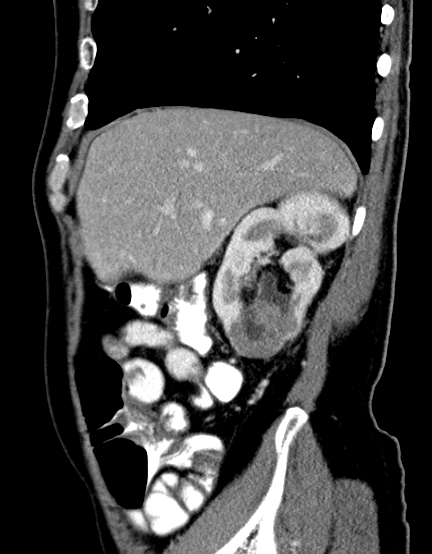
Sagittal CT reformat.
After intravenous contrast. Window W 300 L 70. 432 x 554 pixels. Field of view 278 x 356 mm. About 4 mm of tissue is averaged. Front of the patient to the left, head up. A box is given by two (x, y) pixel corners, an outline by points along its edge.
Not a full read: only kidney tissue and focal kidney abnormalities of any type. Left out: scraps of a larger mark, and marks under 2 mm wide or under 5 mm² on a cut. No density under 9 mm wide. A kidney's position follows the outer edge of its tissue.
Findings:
Right kidney tissue: outline (306, 193) (325, 195) (337, 202) (348, 214) (350, 229) (345, 241) (341, 245) (318, 257) (319, 265) (323, 271) (323, 279) (311, 304) (302, 317) (302, 327) (299, 328) (296, 318) (293, 314) (293, 310) (298, 304) (295, 301) (292, 301) (286, 306) (278, 306) (267, 303) (264, 308) (258, 308) (252, 313) (250, 311) (242, 311) (240, 320) (231, 325) (229, 327) (230, 330) (226, 333) (218, 314) (212, 306) (212, 289) (214, 286) (215, 278) (225, 258) (226, 250) (231, 244) (241, 221) (250, 213) (259, 208) (280, 207) (287, 198).
51 mm focal lesion of the right kidney, outline (290, 301) (298, 302) (293, 312) (296, 316) (297, 323) (299, 325) (299, 331) (294, 337) (289, 339) (274, 356) (269, 360) (260, 358) (247, 358) (241, 354) (238, 354) (235, 351) (228, 337) (229, 326) (239, 320) (241, 311) (249, 310) (252, 313) (257, 308) (263, 308) (266, 303) (284, 306); average density 55 HU, lower than the kidney tissue beside it (about 130 HU).